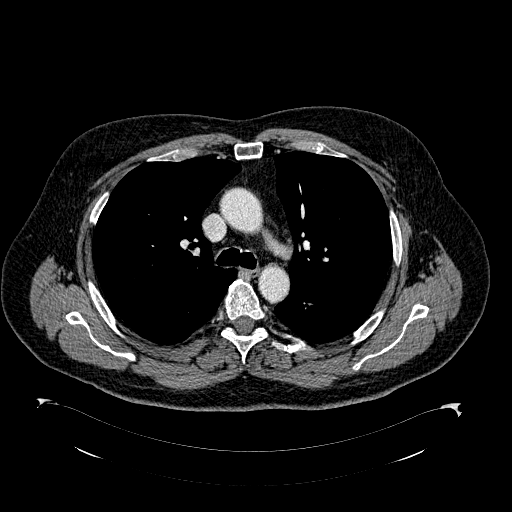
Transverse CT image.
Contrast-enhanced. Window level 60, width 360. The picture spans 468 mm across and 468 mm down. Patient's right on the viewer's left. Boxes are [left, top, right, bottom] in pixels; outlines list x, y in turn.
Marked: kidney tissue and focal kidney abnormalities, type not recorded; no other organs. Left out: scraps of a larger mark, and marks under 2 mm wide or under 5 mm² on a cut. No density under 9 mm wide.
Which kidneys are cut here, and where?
This slice is about 17 cm above the level of the kidneys and shows no kidney.
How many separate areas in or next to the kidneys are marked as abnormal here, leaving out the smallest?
None.